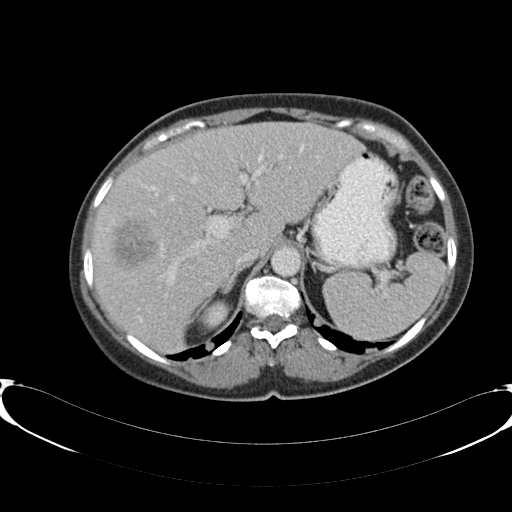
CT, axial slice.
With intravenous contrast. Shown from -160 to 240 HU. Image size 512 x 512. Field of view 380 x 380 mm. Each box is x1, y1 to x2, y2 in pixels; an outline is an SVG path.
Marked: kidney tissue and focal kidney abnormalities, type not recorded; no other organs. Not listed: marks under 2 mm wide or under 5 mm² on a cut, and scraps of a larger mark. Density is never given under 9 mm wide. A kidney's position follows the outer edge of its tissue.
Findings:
Right kidney x1=193 y1=300 x2=230 y2=328, at the level of its upper pole. The left kidney is not seen on this cut.
The right kidney shows no marked focal lesion here.